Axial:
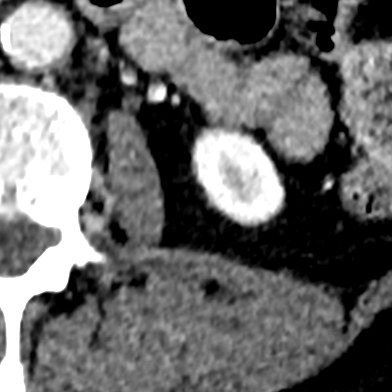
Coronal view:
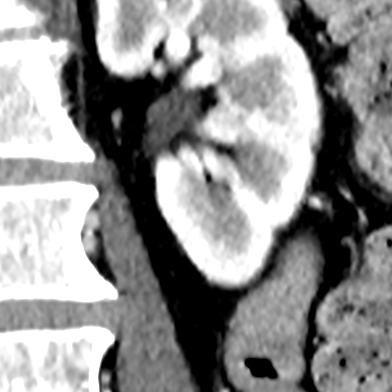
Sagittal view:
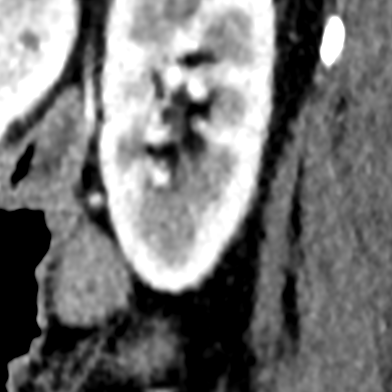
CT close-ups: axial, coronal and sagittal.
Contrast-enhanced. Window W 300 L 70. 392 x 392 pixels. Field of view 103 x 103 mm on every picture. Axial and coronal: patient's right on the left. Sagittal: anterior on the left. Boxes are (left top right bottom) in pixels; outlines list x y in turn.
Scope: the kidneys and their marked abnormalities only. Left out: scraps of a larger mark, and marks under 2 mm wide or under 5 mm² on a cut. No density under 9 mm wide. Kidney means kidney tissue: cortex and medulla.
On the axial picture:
Left kidney tissue: (189 123 288 229); the slice crosses its lower third.
No focal abnormality is marked in the left kidney on this image.
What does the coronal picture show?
Left kidney tissue: (93 0 324 291) (partly outside the picture).
No focal abnormality is marked in the left kidney on this image.
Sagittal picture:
Left kidney (94 0 280 298) (partly outside the picture).
No focal abnormality is marked in the left kidney on this image.